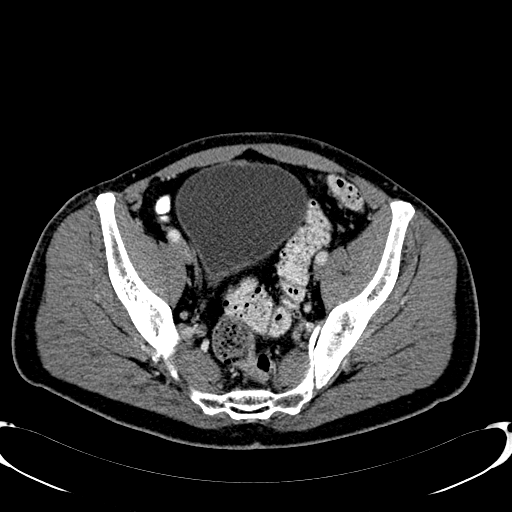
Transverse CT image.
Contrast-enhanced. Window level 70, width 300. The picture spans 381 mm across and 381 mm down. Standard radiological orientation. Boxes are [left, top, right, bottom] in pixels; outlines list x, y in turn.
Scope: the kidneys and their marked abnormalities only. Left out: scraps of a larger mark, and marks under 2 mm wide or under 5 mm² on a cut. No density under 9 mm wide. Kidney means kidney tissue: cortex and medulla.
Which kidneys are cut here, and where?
No kidney is on this slice, which lies roughly 14 cm below the level of the kidneys.
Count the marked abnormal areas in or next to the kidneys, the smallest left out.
None.